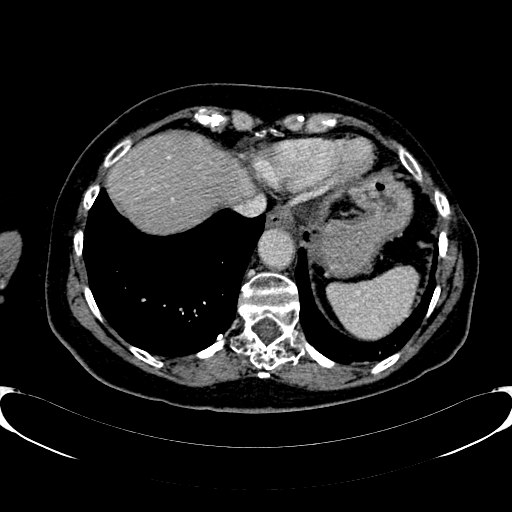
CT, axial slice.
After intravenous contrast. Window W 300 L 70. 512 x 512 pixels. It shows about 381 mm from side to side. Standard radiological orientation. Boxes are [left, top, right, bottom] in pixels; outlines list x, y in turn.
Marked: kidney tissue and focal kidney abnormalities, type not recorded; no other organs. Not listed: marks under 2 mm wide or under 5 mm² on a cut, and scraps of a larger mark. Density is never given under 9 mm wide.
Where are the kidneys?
The slice lies above the level of the kidneys, by less than 3 cm; no kidney tissue is cut.
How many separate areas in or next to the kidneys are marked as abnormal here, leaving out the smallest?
None.